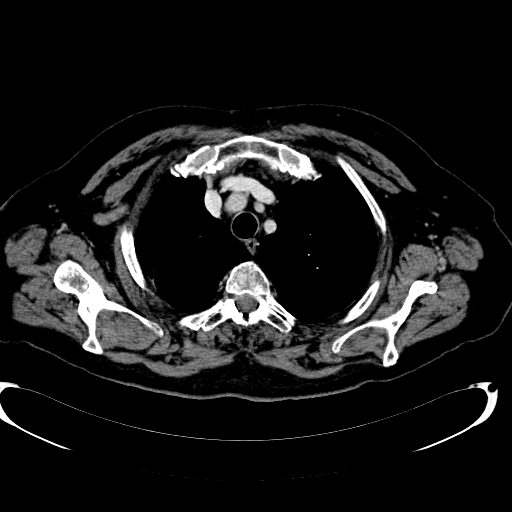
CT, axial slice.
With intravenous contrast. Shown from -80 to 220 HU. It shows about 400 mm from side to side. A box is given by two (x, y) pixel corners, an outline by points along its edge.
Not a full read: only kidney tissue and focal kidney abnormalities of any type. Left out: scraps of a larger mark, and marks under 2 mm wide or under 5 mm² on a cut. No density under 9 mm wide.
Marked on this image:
The slice lies above the level of the kidneys, by about 26 cm; no kidney tissue is cut.